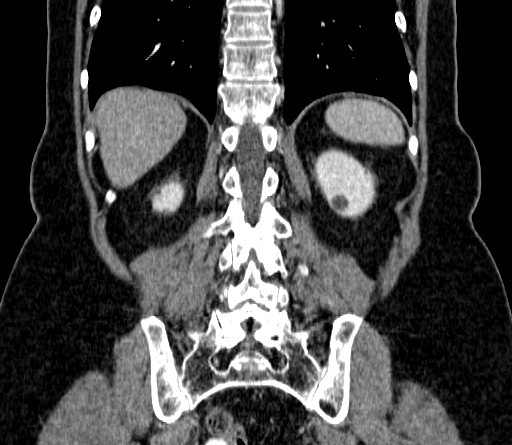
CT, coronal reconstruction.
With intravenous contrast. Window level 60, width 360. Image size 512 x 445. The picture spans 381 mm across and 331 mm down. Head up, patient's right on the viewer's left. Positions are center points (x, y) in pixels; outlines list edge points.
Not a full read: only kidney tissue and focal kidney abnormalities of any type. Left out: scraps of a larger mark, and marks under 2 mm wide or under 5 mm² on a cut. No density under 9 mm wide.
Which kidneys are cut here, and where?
Right kidney tissue: outline (170, 183) (177, 183) (180, 185) (181, 188) (180, 202) (174, 208) (157, 208) (155, 205) (155, 197) (160, 194) (160, 191) (162, 187) (164, 187). Left kidney tissue: outline (328, 151) (342, 151) (346, 155) (350, 155) (362, 167) (370, 172) (373, 179) (377, 180) (374, 197) (370, 206) (356, 220) (347, 220) (341, 217) (341, 210) (345, 209) (348, 206) (348, 201) (344, 196) (335, 196) (330, 202) (327, 202) (326, 195) (320, 187) (320, 181) (317, 177) (317, 161) (322, 155).
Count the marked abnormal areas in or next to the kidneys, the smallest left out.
Two.
Focal lesion of the right kidney, lateral part, 1.1 x 0.8 cm, at center (155, 190).
Focal lesion of the left kidney, medial part, 1.6 x 1.5 cm, at center (338, 205); average density 10 HU, lower than the kidney tissue beside it (about 165 HU).